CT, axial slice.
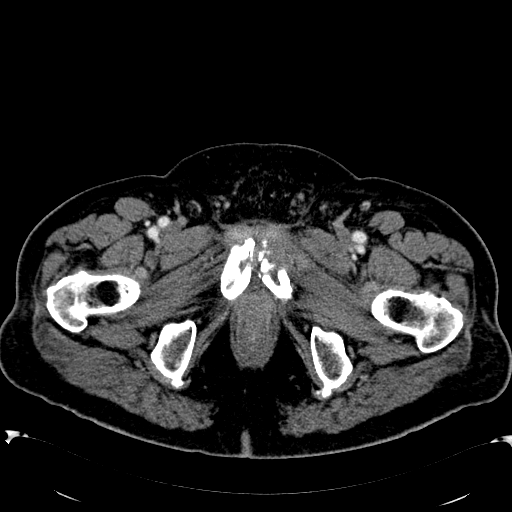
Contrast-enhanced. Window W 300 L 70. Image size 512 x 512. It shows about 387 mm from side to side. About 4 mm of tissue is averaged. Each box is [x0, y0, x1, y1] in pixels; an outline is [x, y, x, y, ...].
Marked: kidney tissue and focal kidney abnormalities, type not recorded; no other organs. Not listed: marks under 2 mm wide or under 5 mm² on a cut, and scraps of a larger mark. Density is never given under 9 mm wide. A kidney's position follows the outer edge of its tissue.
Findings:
No kidney is on this slice, which lies roughly 21 cm below the level of the kidneys.